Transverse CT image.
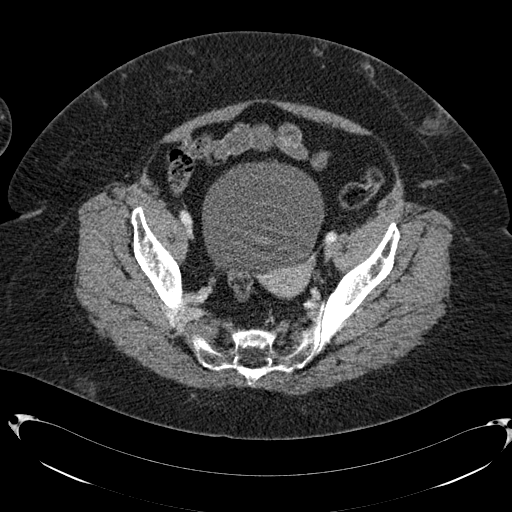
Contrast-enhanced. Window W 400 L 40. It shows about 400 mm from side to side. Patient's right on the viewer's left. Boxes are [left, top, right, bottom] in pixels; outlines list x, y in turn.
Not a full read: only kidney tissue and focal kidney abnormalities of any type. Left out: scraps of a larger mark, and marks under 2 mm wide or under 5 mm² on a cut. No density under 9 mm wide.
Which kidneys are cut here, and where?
This slice is roughly 9 cm below the level of the kidneys and shows no kidney.
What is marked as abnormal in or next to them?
None.